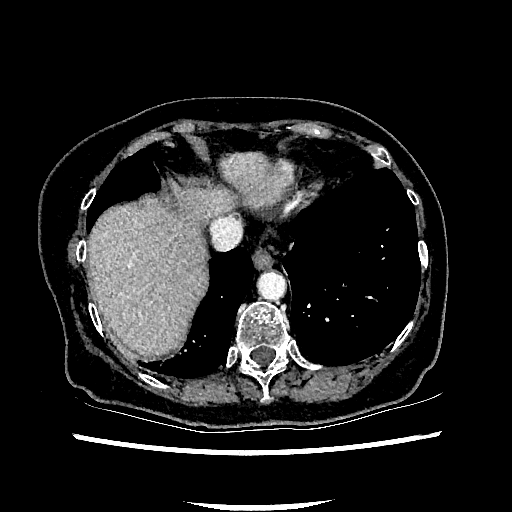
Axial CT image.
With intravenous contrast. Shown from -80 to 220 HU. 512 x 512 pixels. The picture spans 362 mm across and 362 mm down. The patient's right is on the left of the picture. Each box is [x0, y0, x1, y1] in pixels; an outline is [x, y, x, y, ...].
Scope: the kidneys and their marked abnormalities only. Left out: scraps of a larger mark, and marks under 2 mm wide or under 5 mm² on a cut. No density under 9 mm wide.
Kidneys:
No kidney is on this slice, which lies about 6 cm above the level of the kidneys.